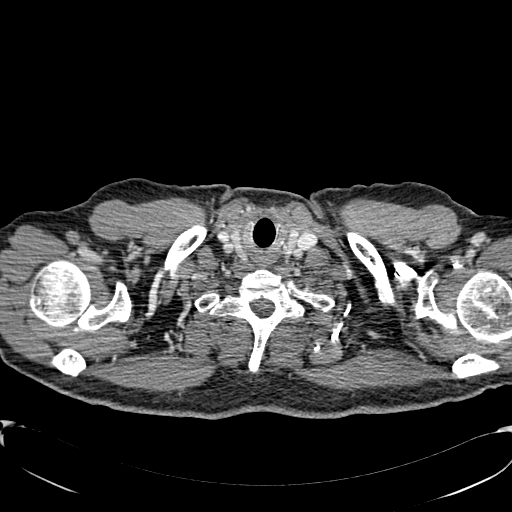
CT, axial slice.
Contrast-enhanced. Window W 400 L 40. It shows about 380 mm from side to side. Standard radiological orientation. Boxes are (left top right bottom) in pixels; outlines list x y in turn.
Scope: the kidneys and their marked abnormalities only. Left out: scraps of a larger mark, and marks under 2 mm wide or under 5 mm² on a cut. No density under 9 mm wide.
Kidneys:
This slice is roughly 27 cm above the level of the kidney and shows no kidney.